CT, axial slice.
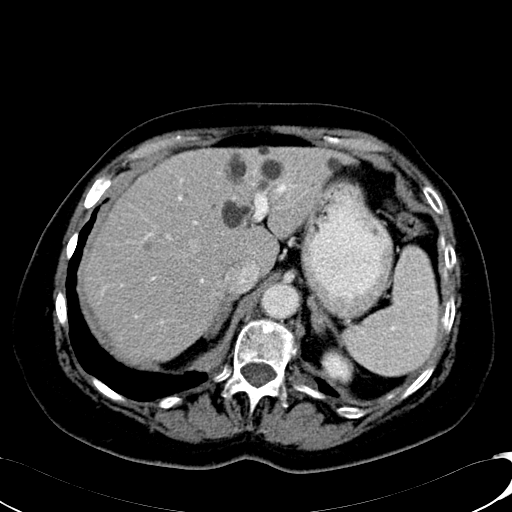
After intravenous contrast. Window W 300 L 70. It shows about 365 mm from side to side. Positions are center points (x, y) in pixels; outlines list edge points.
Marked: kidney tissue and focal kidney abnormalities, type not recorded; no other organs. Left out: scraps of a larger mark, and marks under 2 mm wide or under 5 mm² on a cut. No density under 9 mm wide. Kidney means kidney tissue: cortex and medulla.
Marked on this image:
The right kidney is not seen on this cut. Left kidney tissue: outline (330, 351) (341, 353) (351, 363) (352, 376) (351, 379) (348, 382) (341, 382) (340, 380) (334, 379) (333, 377) (330, 377) (324, 370) (323, 363) (321, 361) (323, 360) (323, 356) (325, 353); the slice crosses its upper third.
The left kidney shows no marked lesion here.